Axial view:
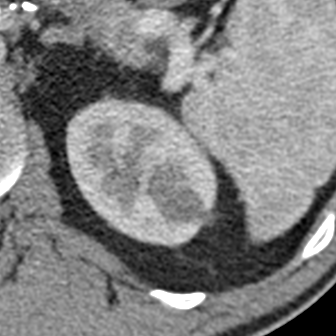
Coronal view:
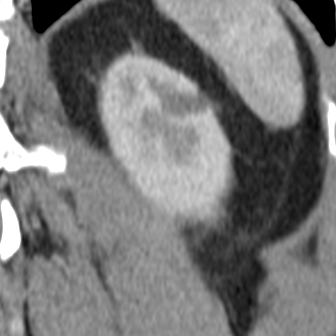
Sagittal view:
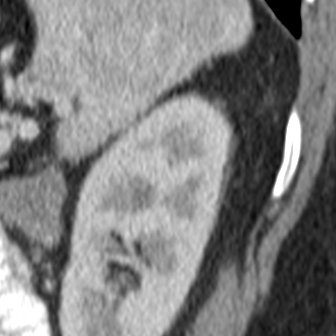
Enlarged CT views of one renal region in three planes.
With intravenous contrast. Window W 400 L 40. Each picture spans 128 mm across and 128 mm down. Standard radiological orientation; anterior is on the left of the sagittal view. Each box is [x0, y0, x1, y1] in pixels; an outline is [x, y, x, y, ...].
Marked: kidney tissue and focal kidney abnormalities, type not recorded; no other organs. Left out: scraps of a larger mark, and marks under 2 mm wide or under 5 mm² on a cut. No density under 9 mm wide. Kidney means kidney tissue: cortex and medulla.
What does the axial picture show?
The left renal parenchyma is at [64, 95, 219, 248], cut through its upper pole.
[{"finding": "lesion", "kidney": "left", "site": "posterolateral part", "size": "6 mm", "notes": "marked on only a few slices", "location": "[201, 205, 220, 224]"}]
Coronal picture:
Left kidney tissue: [97, 46, 234, 225].
[{"finding": "lesion", "kidney": "left", "site": "lateral upper pole", "location": "[196, 88, 215, 100]"},
{"finding": "lesion", "kidney": "left", "site": "lateral upper pole", "notes": "marked on only a few slices", "location": "point (211, 104)"}]
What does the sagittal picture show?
Left kidney [56, 91, 236, 335] (partly outside the picture).
[{"finding": "lesion", "kidney": "left", "site": "upper pole", "location": "[204, 87, 223, 100]"},
{"finding": "lesion", "kidney": "left", "site": "upper pole", "notes": "drawn on only a few slices", "location": "point (215, 104)"}]
Axial [201, 205, 220, 224], coronal point (211, 104) and sagittal point (215, 104) show the same lesion: left kidney, posterolateral upper pole, 6 mm on the axial cut, marked on only a few slices.